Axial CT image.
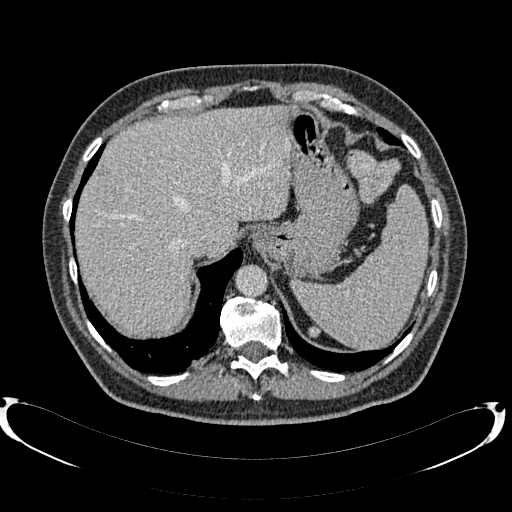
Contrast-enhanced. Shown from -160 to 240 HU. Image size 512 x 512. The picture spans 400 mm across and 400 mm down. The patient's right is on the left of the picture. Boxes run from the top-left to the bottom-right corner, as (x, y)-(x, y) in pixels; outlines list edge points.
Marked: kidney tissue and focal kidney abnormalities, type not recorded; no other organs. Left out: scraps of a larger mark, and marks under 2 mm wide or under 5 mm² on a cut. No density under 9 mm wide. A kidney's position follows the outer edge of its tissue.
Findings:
The slice lies above the level of the kidneys, by less than 3 cm; no kidney tissue is cut.